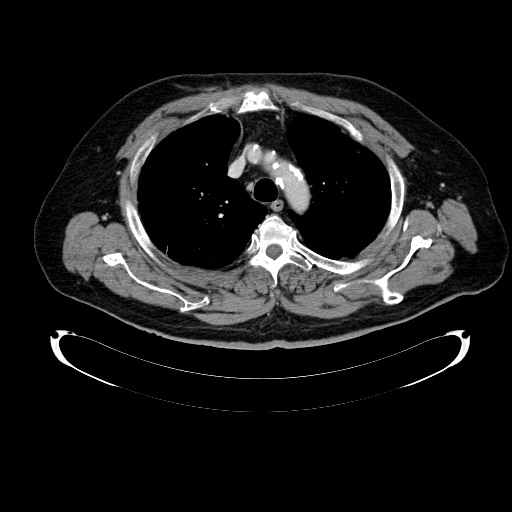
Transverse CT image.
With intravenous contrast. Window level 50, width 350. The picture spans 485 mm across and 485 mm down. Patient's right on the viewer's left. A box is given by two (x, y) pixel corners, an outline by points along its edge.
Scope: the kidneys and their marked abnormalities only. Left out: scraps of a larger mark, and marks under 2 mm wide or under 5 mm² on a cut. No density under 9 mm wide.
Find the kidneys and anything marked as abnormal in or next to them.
This slice is about 21 cm above the level of the kidneys and shows no kidney.